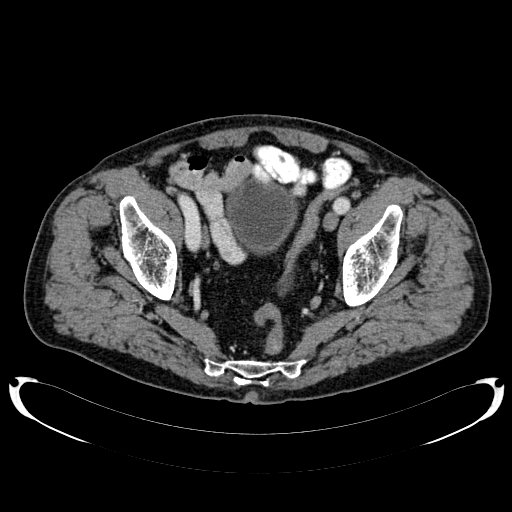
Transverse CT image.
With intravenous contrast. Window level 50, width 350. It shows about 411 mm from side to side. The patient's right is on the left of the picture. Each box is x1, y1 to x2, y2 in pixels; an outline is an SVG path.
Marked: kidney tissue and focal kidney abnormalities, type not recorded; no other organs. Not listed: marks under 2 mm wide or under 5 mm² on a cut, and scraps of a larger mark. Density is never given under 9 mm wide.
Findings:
This slice is about 11 cm below the level of the kidneys and shows no kidney.